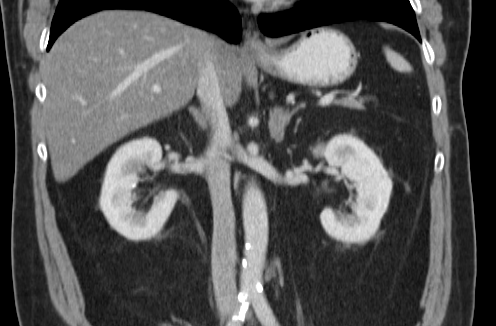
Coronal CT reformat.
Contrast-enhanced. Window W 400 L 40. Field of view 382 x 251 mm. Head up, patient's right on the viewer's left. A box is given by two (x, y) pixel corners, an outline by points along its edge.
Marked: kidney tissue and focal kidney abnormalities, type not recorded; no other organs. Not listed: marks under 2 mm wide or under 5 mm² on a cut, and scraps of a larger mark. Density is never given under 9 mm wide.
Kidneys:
Right kidney tissue: (98, 135)-(180, 244). Left kidney tissue: (312, 133)-(395, 245).
No abnormality is recorded in either kidney on this cut.